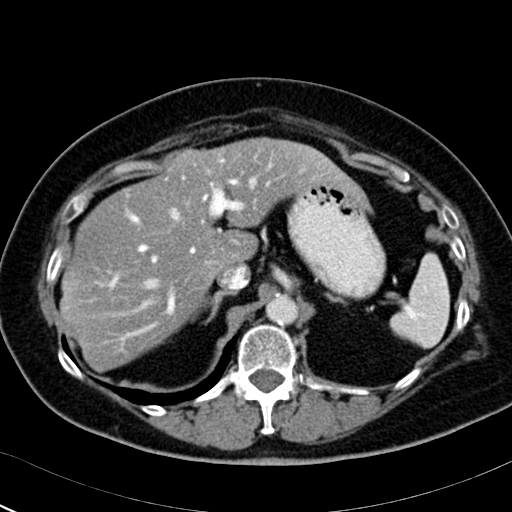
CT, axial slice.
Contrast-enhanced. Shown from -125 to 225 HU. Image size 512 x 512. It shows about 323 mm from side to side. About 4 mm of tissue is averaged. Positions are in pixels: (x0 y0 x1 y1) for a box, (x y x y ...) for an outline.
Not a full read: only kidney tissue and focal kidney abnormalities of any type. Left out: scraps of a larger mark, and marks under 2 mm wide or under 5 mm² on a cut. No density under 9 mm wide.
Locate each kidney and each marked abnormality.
This slice is less than 3 cm above the level of the kidneys and shows no kidney.